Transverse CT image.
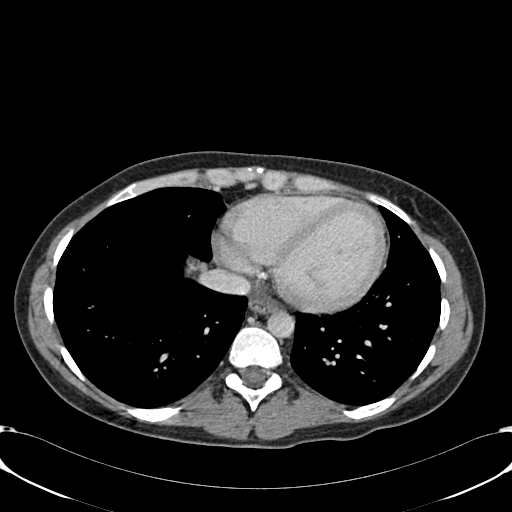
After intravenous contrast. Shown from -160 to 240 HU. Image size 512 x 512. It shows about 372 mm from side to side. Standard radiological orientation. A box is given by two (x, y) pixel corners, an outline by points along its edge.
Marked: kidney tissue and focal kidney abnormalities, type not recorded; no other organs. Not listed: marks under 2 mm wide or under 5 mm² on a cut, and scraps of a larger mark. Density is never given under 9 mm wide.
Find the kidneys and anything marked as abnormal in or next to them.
No kidney is on this slice, which lies about 4 cm above the level of the kidneys.